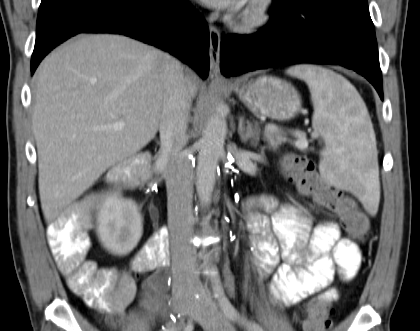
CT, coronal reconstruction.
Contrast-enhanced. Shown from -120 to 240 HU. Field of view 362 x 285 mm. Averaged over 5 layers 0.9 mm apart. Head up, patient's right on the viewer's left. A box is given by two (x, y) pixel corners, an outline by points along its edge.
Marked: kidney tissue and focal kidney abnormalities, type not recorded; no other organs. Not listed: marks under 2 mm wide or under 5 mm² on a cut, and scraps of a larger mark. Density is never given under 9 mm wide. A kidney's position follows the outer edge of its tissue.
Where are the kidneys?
Right kidney tissue: outline (110, 190) (117, 190) (124, 198) (136, 202) (142, 223) (142, 234) (137, 245) (131, 252) (123, 256) (117, 256) (105, 249) (97, 235) (96, 221) (99, 207) (103, 195). The left kidney is not seen on this cut.
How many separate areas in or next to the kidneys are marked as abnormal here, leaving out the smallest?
None.
No focal abnormality is marked in the right kidney on this image.